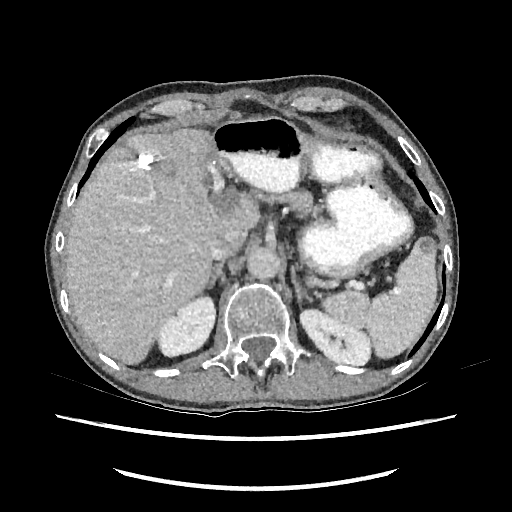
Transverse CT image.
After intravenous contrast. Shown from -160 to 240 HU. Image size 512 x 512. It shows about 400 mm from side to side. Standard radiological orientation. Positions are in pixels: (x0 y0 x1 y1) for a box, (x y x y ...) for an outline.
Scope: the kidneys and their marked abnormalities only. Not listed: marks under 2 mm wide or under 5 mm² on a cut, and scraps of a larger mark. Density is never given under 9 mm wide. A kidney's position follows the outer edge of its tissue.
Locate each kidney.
Right kidney (158 295 218 358), cut through its upper pole. Left kidney tissue: (298 309 372 368), at the level of its upper pole.
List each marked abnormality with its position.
No focal abnormality is marked in either kidney on this image.